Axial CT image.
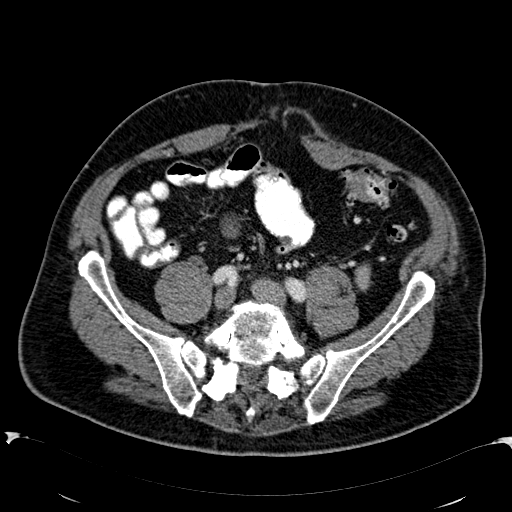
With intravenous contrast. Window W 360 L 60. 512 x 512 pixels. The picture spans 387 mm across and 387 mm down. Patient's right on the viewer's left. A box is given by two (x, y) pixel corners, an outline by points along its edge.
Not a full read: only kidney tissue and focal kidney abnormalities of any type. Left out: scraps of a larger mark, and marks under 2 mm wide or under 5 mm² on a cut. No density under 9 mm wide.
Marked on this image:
The slice lies below the level of the kidneys, by roughly 7 cm; no kidney tissue is cut.